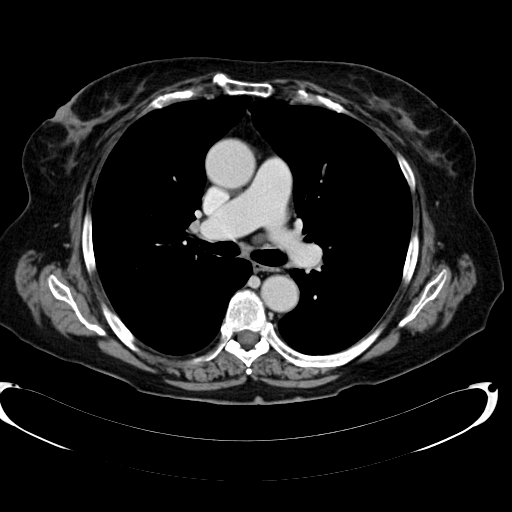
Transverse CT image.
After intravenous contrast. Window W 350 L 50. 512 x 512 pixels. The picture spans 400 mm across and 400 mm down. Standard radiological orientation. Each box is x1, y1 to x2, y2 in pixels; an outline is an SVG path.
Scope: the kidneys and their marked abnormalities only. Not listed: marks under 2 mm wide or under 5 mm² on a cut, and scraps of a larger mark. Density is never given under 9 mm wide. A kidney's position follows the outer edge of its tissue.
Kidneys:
No kidney is on this slice, which lies roughly 17 cm above the level of the kidneys.